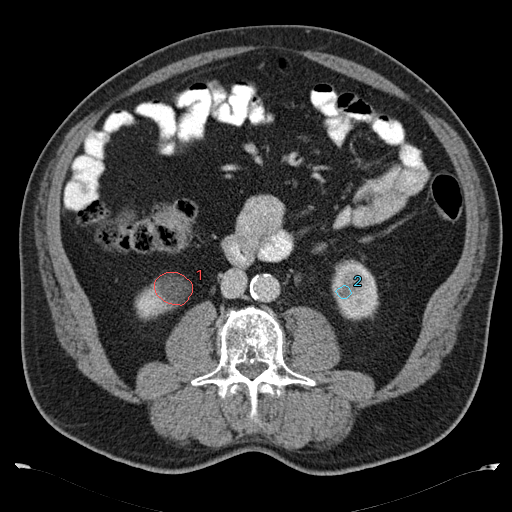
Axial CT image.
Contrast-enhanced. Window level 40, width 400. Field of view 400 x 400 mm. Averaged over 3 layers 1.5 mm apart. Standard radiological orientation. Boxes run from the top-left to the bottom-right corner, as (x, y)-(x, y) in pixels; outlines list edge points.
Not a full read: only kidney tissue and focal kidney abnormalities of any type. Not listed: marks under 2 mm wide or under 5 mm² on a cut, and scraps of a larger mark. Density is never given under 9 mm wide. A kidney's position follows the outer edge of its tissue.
Right kidney tissue: outline (152, 286) (156, 287) (158, 294) (165, 300) (170, 302) (172, 306) (163, 309) (153, 316) (144, 316) (140, 312) (139, 300) (142, 295), at the level of its lower third. Left kidney tissue: outline (346, 261) (356, 261) (359, 264) (364, 265) (374, 276) (379, 303) (376, 307) (374, 315) (372, 316) (363, 317) (360, 320) (353, 320) (348, 319) (340, 311) (337, 299) (335, 298) (333, 293) (333, 280) (335, 273) (337, 272) (338, 266), cut through its lower third.
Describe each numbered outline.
1. 2.8 x 2.3 cm focal abnormality of the right kidney, anteromedial part, about 0 HU inside, hypodense to the adjacent parenchyma (95 HU).
2. The left kidney has a focal abnormality of 1.0 x 0.8 cm, medial part.